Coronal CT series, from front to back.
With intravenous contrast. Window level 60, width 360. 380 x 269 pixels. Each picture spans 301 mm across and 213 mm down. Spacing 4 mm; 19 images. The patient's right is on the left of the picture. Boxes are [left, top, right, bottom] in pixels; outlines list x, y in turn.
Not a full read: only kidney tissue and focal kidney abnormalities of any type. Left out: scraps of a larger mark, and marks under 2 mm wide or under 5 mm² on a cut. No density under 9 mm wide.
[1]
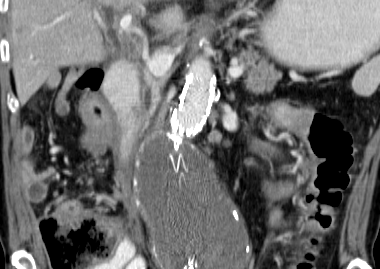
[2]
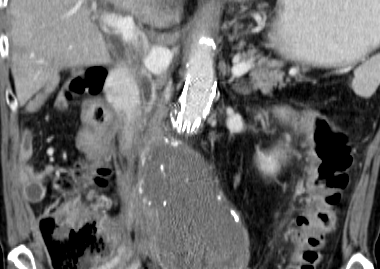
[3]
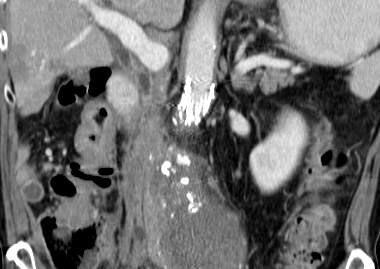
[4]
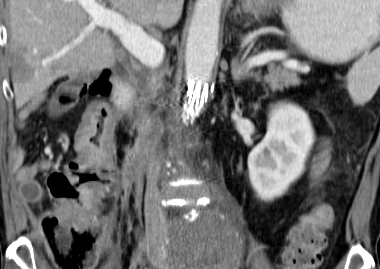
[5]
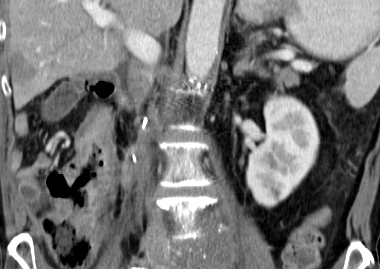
Left kidney: first seen on image 2. On image 2, left kidney [256, 148, 285, 175]. A focal lesion on the left continues beyond image 5.
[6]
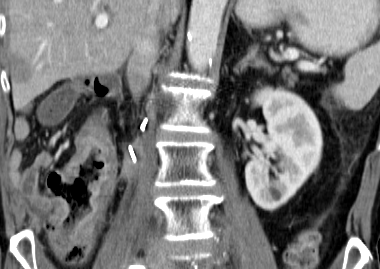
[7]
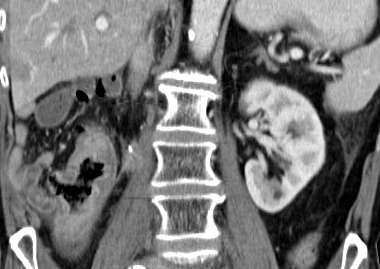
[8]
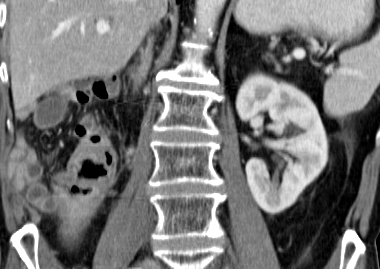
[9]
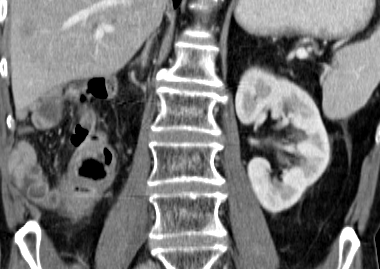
On image 9, left kidney outline [252, 68, 258, 68, 269, 72, 279, 78, 289, 80, 306, 91, 312, 97, 320, 112, 322, 122, 325, 126, 327, 136, 330, 142, 330, 160, 326, 170, 321, 177, 303, 194, 300, 200, 295, 205, 277, 214, 269, 212, 261, 205, 249, 178, 248, 164, 250, 160, 255, 157, 264, 158, 268, 161, 270, 165, 271, 177, 280, 181, 282, 179, 284, 169, 296, 166, 301, 161, 300, 156, 297, 151, 297, 142, 301, 139, 303, 132, 301, 129, 297, 129, 291, 121, 286, 119, 285, 116, 288, 113, 286, 110, 284, 110, 280, 117, 275, 117, 269, 110, 268, 110, 265, 116, 260, 116, 252, 124, 249, 125, 243, 124, 240, 121, 240, 119, 237, 116, 235, 108, 237, 89, 243, 75]. 13 mm focal lesion of the left kidney, anterior lower pole, seen from image 5 to 7; on image 6 it is at [268, 184, 283, 202]; average density 10 HU, lower than the kidney tissue beside it (about 135 HU). 16 mm focal lesion of the left kidney, anterior mid portion, on images 7 to 9, widest on image 8 at [285, 120, 307, 138]; attenuation near 10 HU, hypodense to the adjacent parenchyma (170 HU).
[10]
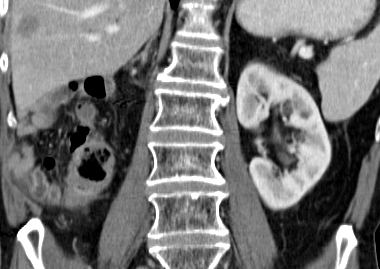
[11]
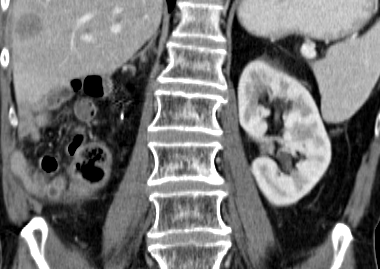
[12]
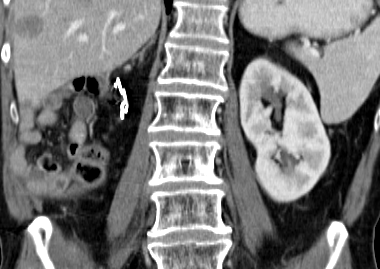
On image 11, left kidney [236, 57, 333, 208]. The left kidney has a focal lesion of 8 mm, lateral mid portion, on image 10 at [299, 110, 311, 121].
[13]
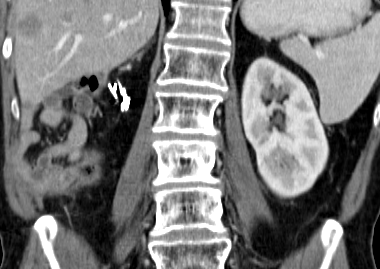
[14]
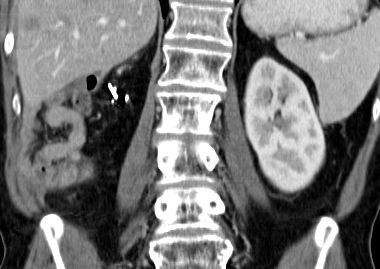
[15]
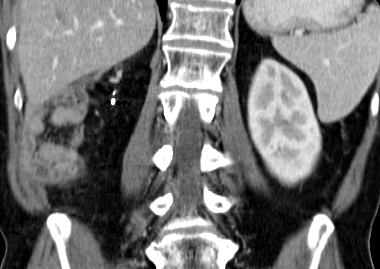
On image 13, left kidney [240, 54, 331, 199]. No focal lesion is marked on images 13 to 15.
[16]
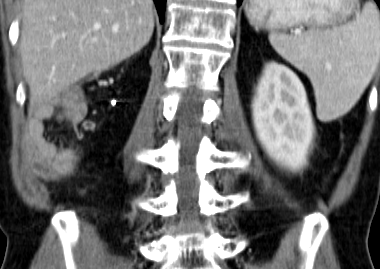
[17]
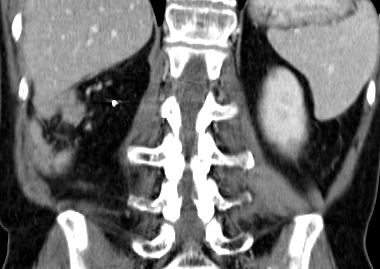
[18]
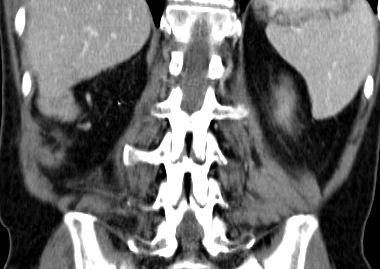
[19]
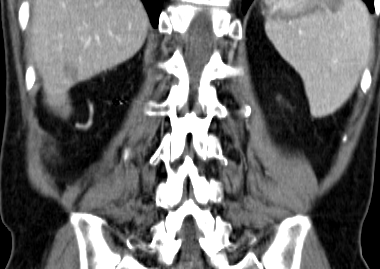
Images 16 to 19: no focal lesion recorded. The left kidney ends on image 18.
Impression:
The right kidney is absent.
Left kidney: about 13 cm long, about 230 mL of kidney tissue, three marked focal lesions seen on these images.